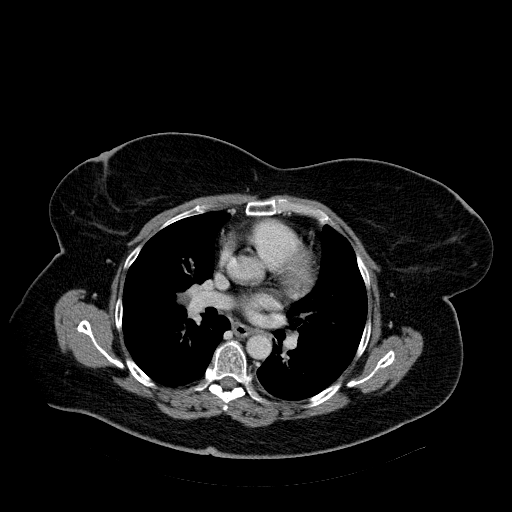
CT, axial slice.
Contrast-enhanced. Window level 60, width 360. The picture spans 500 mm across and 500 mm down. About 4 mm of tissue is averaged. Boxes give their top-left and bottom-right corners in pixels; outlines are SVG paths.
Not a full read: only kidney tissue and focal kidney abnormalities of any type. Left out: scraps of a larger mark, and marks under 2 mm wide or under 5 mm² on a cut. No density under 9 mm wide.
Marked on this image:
This slice is roughly 14 cm above the level of the kidneys and shows no kidney.